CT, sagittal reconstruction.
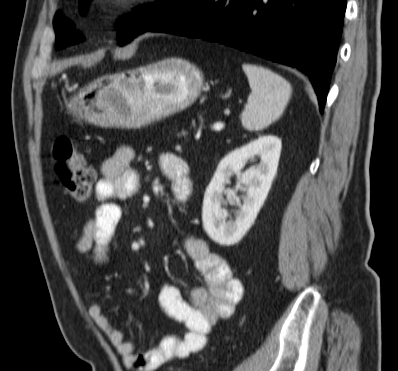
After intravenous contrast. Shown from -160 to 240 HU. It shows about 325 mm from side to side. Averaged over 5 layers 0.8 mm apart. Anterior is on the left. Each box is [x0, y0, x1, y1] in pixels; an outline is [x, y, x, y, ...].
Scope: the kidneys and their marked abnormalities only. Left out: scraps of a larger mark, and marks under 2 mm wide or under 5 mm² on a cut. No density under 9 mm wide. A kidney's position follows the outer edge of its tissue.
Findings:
Left kidney tissue: [200, 132, 283, 248].
No focal abnormality is marked in the left kidney on this image.